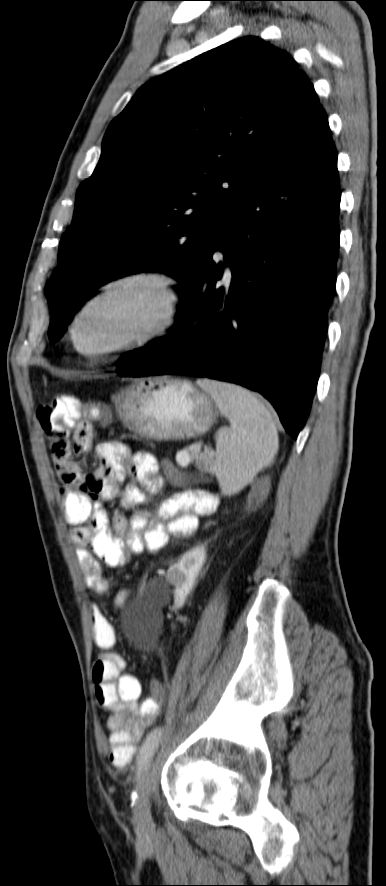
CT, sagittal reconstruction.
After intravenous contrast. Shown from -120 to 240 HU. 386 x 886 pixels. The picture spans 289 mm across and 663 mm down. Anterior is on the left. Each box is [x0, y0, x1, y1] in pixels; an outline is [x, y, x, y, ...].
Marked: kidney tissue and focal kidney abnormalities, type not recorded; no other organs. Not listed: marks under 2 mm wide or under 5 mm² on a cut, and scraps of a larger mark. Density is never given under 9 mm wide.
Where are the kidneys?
Left kidney [165, 544, 208, 612].
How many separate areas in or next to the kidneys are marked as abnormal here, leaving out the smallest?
None to list on this cut.